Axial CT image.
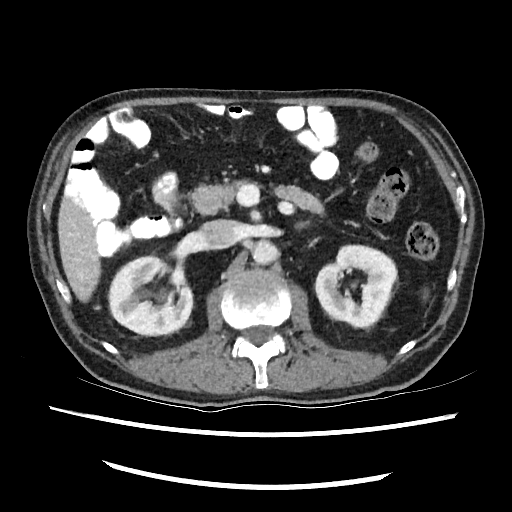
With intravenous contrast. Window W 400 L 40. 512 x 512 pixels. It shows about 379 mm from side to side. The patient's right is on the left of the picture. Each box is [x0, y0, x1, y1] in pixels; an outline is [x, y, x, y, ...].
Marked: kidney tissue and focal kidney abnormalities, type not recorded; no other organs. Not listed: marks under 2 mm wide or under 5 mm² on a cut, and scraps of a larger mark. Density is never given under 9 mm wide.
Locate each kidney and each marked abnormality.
The right renal parenchyma is at [107, 255, 195, 338]. Left kidney [313, 243, 399, 330].
No lesion is recorded in either kidney on this cut.